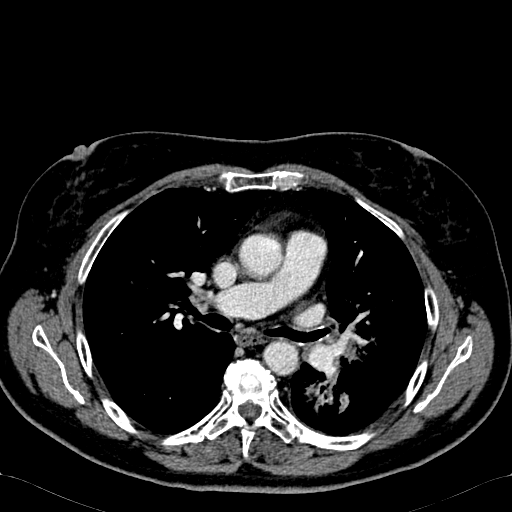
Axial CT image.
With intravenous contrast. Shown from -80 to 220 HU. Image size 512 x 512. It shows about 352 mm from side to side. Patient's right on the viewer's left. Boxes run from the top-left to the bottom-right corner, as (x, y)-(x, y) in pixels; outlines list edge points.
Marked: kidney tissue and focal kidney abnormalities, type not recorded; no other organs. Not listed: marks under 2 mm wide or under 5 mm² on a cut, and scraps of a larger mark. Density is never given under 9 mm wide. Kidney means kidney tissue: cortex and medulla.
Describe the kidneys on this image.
This slice is about 15 cm above the level of the kidney and shows no kidney.